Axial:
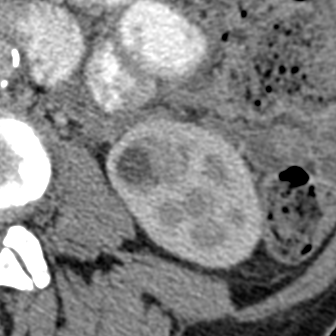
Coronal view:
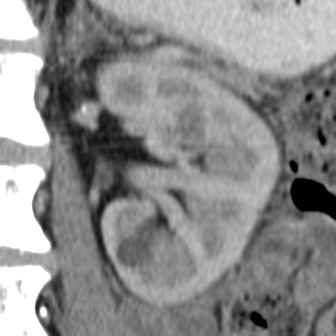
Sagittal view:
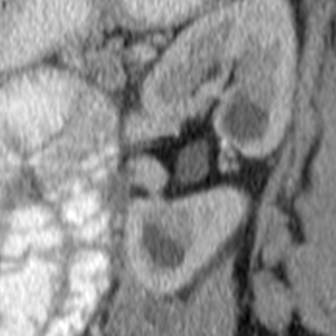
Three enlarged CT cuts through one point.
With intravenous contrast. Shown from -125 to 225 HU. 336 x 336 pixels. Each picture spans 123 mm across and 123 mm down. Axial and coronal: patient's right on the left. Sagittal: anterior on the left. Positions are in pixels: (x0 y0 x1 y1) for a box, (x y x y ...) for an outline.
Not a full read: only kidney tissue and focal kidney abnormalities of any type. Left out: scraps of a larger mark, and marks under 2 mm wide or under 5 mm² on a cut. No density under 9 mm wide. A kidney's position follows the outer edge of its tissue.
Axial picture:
Left kidney tissue: (104 118 264 269), at the level of its lower third.
[{"finding": "abnormality", "kidney": "left", "site": "medial part", "size": "17 x 13 mm", "density": "average density 5 HU, close to water in density", "location": "(114 144 161 187)"}]
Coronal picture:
Left kidney tissue: outline (122 55 149 58 170 63 190 69 216 80 246 104 260 119 265 121 273 139 279 147 279 168 277 172 278 181 268 194 251 233 241 250 233 261 205 291 190 297 179 304 154 303 149 300 144 300 139 296 120 278 118 270 103 242 101 222 110 202 118 198 133 202 142 202 146 199 145 191 166 189 172 197 156 200 156 207 153 211 152 221 142 225 132 237 124 239 118 249 118 257 123 263 131 267 140 266 150 258 151 248 158 231 171 231 171 219 186 217 192 208 192 205 185 200 182 187 173 173 177 166 173 162 152 152 148 148 144 139 133 132 132 123 129 119 110 112 107 109 97 80 103 67 107 63).
[{"finding": "abnormality", "kidney": "left", "site": "medial lower third", "size": "18 x 12 mm", "location": "(115 221 159 269)"}]
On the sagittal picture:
Left kidney tissue: in two parts, outline (244 0 287 0 290 3 288 7 292 11 298 57 296 60 295 86 292 96 290 122 279 148 273 153 265 156 256 158 248 157 240 152 230 140 216 132 215 126 209 118 193 119 189 117 182 117 180 119 182 121 177 131 166 132 159 137 150 138 146 143 134 145 127 144 122 129 125 126 128 117 140 106 142 85 145 76 149 71 160 60 169 47 199 18 211 10 218 9 229 2) and outline (222 187 242 189 248 202 249 213 221 243 200 270 196 278 181 289 169 293 154 291 137 280 135 278 133 266 128 258 128 250 125 241 125 212 131 201 151 200 157 202 167 202 180 198 189 198 194 194 200 194 208 190).
[{"finding": "abnormality", "kidney": "left", "site": "lower third", "size": "18 x 11 mm", "location": "(142 222 186 269)"},
{"finding": "abnormality", "kidney": "left", "site": "posterior part", "size": "18 x 16 mm", "location": "(222 91 269 142)"}]
The abnormality at (114 144 161 187) (axial), (115 221 159 269) (coronal) and (142 222 186 269) (sagittal) is one and the same: left kidney, medial lower third, 16 x 15 x 16 mm (transverse x AP x craniocaudal).